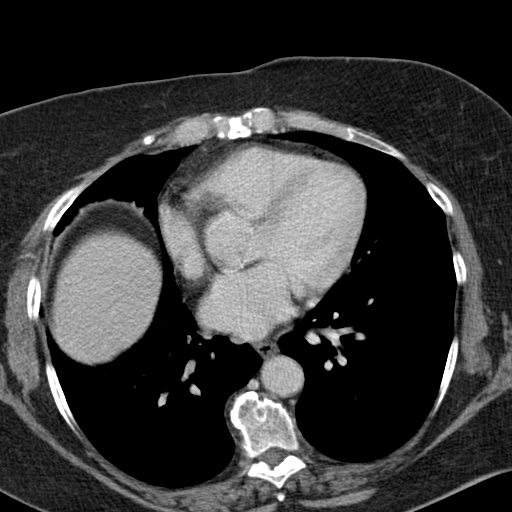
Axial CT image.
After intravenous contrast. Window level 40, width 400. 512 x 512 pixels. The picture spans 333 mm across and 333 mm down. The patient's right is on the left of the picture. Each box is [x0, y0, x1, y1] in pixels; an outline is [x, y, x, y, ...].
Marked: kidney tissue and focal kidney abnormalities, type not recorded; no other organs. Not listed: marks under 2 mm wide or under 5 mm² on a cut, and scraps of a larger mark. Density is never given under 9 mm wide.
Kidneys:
The slice lies above the level of the kidneys, by about 10 cm; no kidney tissue is cut.